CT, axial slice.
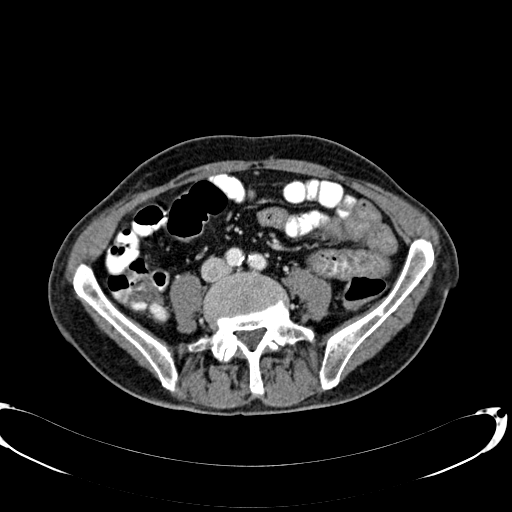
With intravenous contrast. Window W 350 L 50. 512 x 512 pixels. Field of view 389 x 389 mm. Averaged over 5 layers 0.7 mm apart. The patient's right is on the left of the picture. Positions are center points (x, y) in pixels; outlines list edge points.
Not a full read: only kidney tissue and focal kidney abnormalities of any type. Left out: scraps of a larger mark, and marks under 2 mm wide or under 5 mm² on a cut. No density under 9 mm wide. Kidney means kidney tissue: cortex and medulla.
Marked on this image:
The slice lies below the level of the kidney, by about 4 cm; no kidney tissue is cut.